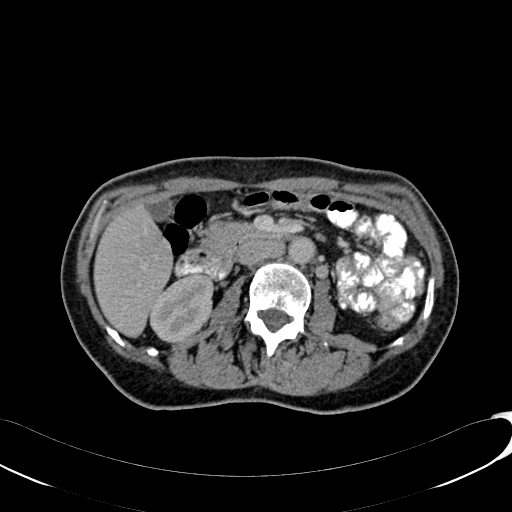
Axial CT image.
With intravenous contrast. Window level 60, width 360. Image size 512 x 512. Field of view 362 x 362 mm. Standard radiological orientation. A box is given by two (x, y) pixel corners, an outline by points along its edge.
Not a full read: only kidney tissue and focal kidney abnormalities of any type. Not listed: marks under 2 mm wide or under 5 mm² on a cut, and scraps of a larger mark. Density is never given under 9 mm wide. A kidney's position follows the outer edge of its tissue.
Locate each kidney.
The right renal parenchyma is at (149, 272)-(216, 346); the slice crosses its lower pole. This cut lies at the very end of the left kidney.
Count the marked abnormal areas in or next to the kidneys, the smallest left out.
None.
No focal abnormality is recorded in the right kidney on this cut.